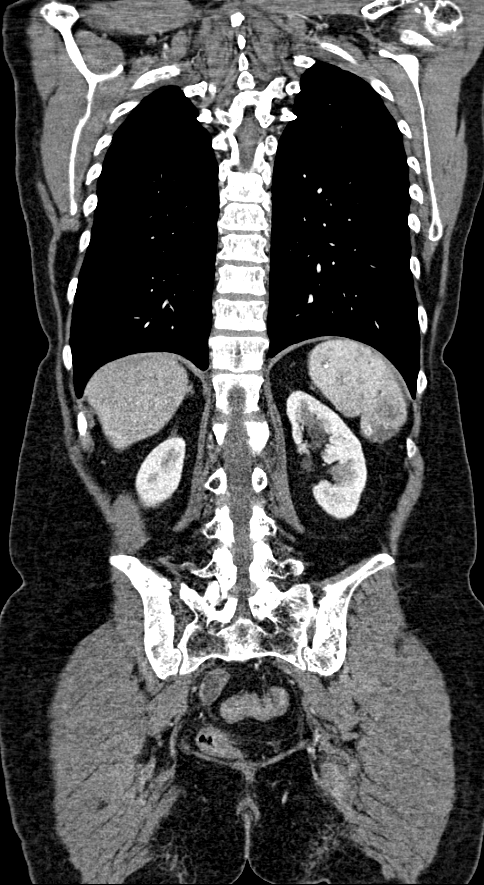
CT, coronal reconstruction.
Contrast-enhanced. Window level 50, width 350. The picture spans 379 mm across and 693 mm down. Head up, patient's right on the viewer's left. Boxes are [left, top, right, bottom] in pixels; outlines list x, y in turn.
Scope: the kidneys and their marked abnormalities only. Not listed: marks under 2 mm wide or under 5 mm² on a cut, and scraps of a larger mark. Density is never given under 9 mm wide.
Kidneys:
Right kidney [135, 434, 187, 507]. Left kidney [284, 389, 369, 519].
No focal abnormality is marked in either kidney on this image.